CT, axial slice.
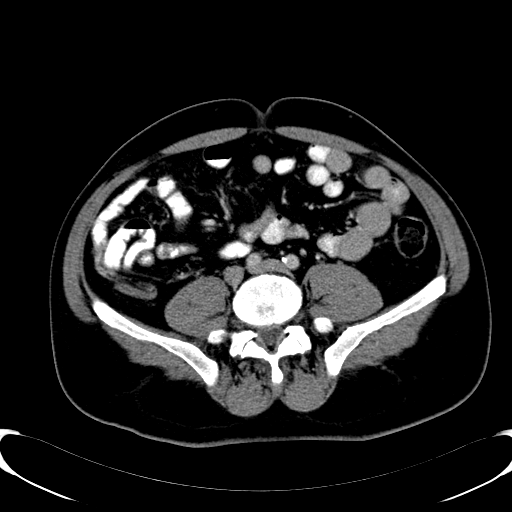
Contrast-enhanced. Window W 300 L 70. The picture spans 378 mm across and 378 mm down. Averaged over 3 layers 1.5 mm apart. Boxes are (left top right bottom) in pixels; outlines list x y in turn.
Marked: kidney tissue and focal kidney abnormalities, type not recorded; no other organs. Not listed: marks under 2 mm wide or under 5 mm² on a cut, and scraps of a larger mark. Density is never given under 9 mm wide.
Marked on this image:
The slice lies below the level of the kidney, by less than 3 cm; no kidney tissue is cut.